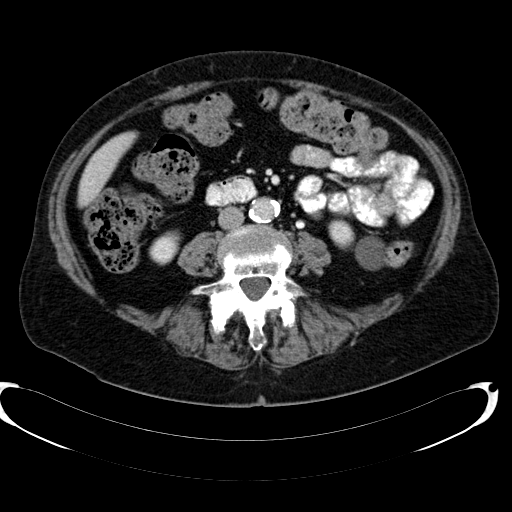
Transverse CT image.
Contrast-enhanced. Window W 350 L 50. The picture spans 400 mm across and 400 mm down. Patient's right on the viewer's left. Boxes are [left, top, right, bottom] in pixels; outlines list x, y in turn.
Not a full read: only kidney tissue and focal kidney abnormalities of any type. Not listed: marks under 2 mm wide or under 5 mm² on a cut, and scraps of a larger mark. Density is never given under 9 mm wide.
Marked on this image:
Right kidney [149, 230, 180, 266], at the level of its lower pole. The left renal parenchyma is at [326, 220, 355, 248], cut through its lower pole.
Lesion of the left kidney, posterolateral part, 2.6 x 2.3 cm, at [354, 236, 385, 271]; mean about 10 HU, close to water in density.
No lesion is recorded in the right kidney on this cut.